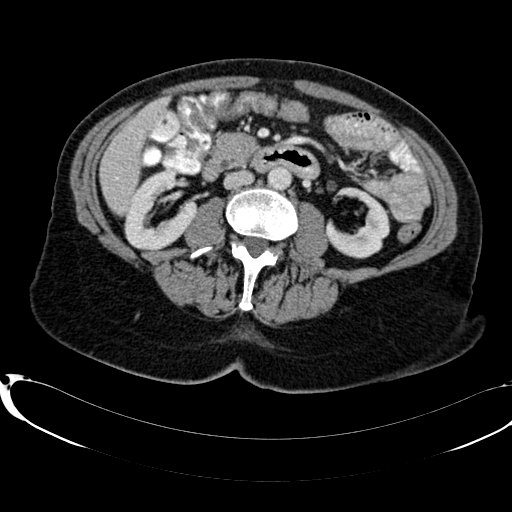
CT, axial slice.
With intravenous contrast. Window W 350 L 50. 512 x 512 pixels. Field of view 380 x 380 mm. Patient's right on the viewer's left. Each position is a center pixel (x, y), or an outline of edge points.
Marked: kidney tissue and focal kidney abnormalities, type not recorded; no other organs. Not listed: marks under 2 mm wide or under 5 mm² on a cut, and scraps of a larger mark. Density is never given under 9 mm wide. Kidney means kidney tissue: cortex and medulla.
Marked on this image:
Right kidney tissue: outline (167, 171) (175, 175) (174, 185) (170, 189) (165, 190) (156, 200) (154, 206) (147, 215) (147, 227) (157, 228) (162, 222) (169, 221) (172, 218) (176, 217) (178, 213) (181, 211) (182, 206) (189, 201) (193, 201) (195, 203) (195, 205) (197, 206) (197, 212) (195, 213) (193, 220) (187, 226) (185, 232) (168, 247) (162, 249) (137, 249) (129, 243) (127, 234) (125, 233) (125, 222) (127, 221) (128, 210) (131, 206) (133, 195) (148, 178) (153, 177) (155, 174) (159, 174) (160, 172); the slice crosses its interpolar region. Left kidney tissue: outline (345, 188) (355, 188) (368, 194) (372, 198) (376, 199) (383, 206) (385, 212) (387, 213) (389, 224) (388, 236) (384, 239) (380, 250) (370, 256) (360, 258) (347, 255) (337, 249) (330, 241) (327, 232) (328, 224) (332, 224) (343, 233) (353, 234) (362, 228) (366, 224) (366, 220) (368, 219) (368, 205) (358, 197) (343, 195) (341, 192).
No focal abnormality is marked in either kidney on this image.